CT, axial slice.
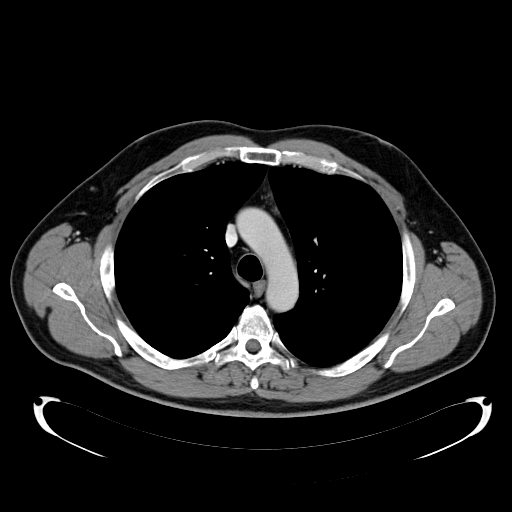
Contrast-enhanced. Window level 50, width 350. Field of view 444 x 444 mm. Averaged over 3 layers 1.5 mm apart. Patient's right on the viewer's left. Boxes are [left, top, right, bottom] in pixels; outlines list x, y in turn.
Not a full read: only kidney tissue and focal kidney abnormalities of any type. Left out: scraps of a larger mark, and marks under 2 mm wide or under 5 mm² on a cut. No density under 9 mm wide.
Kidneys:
The slice lies above the level of the kidneys, by about 21 cm; no kidney tissue is cut.